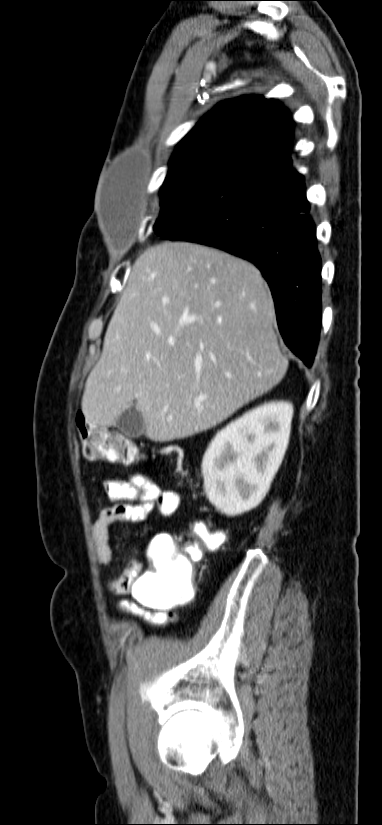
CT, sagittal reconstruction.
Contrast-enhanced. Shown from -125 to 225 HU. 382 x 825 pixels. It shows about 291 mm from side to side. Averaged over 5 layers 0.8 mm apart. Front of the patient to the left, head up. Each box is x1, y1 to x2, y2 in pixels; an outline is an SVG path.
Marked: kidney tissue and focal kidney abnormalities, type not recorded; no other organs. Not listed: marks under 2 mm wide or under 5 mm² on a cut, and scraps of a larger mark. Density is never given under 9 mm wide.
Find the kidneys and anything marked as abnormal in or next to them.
The right renal parenchyma is at x1=200 y1=401 x2=295 y2=518.